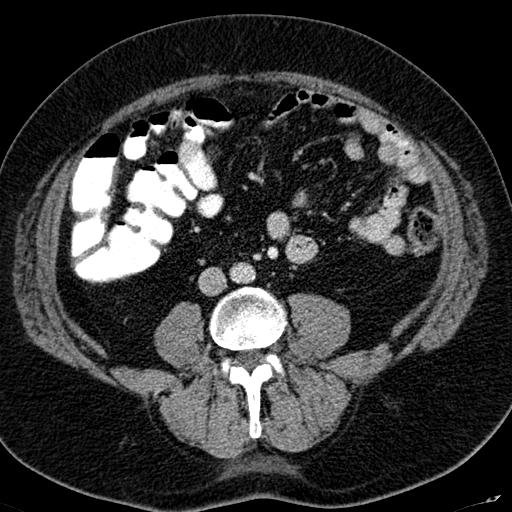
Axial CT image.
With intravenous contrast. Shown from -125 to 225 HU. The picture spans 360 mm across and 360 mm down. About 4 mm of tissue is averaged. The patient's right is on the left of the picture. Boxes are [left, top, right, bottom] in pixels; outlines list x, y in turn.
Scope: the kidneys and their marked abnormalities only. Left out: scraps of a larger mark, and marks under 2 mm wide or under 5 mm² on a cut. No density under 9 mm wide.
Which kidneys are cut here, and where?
The slice lies below the level of the kidneys, by less than 3 cm; no kidney tissue is cut.
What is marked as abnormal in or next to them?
None.